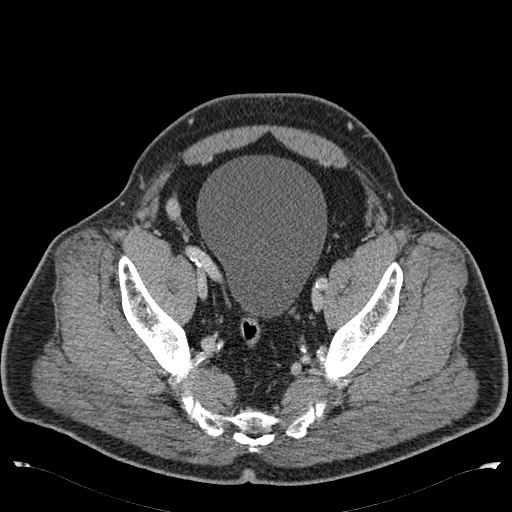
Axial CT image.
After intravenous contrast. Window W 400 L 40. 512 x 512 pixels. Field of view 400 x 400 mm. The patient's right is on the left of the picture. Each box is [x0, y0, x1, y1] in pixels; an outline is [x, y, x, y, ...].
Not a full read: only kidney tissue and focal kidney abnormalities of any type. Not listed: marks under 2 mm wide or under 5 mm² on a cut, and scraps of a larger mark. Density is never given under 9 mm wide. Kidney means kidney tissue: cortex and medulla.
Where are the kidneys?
This slice is roughly 13 cm below the level of the kidneys and shows no kidney.
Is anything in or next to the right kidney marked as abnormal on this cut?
No.
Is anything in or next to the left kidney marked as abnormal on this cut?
No.